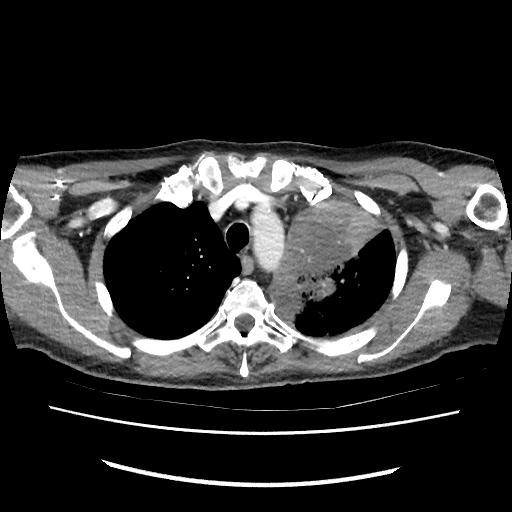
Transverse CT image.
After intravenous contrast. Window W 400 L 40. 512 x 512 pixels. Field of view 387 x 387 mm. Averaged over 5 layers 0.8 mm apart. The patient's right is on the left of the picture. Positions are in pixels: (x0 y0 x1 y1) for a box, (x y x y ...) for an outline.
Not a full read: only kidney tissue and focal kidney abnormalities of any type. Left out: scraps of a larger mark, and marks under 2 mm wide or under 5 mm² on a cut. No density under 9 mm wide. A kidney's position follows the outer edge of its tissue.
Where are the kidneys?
This slice is about 23 cm above the level of the kidney and shows no kidney.
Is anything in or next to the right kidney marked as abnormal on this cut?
No.
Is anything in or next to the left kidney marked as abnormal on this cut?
No.